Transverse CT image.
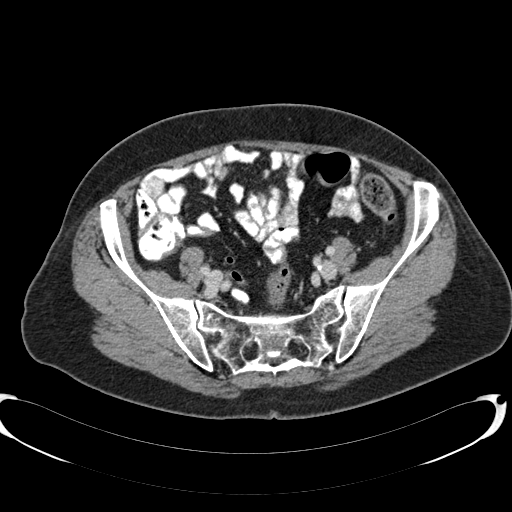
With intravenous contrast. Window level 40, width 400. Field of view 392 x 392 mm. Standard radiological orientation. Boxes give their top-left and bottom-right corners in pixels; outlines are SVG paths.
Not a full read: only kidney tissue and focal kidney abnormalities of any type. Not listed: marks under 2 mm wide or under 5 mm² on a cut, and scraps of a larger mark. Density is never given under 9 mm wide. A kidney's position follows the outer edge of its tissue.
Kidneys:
This slice is roughly 8 cm below the level of the kidneys and shows no kidney.